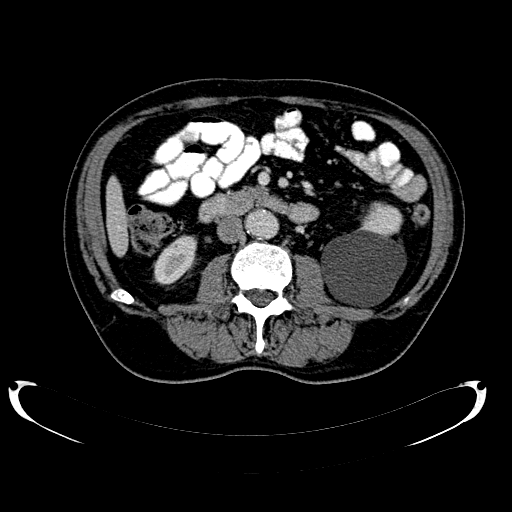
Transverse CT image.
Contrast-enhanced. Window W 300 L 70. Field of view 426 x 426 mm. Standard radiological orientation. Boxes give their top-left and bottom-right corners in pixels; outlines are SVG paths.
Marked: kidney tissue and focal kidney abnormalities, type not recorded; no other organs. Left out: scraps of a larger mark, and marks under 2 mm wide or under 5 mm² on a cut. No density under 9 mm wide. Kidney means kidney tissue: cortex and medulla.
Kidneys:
Right kidney tissue: outline M182 237H192L196 242L194 261L189 269L179 279L168 285H162L158 283L155 279V267L157 262L164 250Z; the slice crosses its lower third. Left kidney tissue: outline M376 206L391 207L395 209L401 217L400 227L393 234L391 239L372 231L366 230L354 231L369 214L370 210Z.
Lesion of the left kidney, 72 x 67 mm, outline M358 230L373 231L396 242L401 243L404 246L407 254L406 266L400 278L397 281L392 294L384 302L372 307H354L343 304L336 300L330 293L322 274L321 256L328 243L337 236H345Z; average density 5 HU, close to water in density.